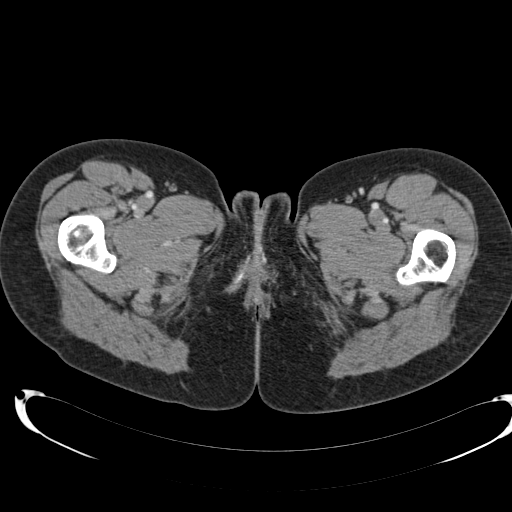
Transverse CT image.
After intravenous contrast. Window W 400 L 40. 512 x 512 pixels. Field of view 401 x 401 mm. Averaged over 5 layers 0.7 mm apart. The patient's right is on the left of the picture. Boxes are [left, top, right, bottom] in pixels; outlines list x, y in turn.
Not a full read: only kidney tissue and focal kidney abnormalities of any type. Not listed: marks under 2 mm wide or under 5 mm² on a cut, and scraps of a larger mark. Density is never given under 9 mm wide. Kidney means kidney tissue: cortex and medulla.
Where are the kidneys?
This slice is about 21 cm below the level of the kidneys and shows no kidney.
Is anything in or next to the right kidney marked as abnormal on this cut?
No.
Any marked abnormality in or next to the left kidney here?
No.